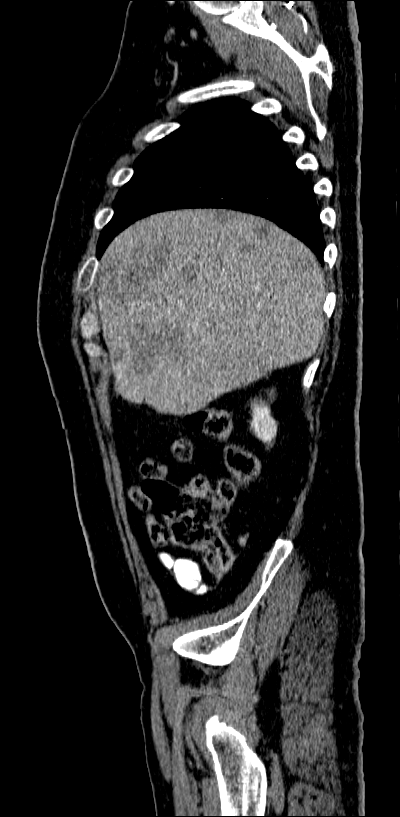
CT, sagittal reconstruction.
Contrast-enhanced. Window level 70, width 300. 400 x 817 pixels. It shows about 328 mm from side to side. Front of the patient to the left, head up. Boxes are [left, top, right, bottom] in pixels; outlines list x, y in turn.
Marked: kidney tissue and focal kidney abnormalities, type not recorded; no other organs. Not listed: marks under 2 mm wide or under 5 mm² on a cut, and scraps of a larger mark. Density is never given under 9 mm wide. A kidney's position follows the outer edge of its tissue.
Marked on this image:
Right kidney tissue: outline [258, 400, 263, 401, 265, 404, 268, 405, 270, 410, 270, 414, 272, 415, 276, 424, 276, 432, 274, 437, 265, 443, 260, 439, 258, 439, 254, 435, 251, 428, 252, 404].
No focal abnormality is marked in the right kidney on this image.